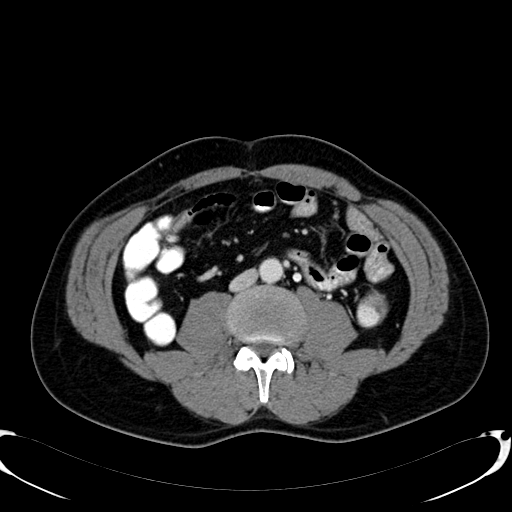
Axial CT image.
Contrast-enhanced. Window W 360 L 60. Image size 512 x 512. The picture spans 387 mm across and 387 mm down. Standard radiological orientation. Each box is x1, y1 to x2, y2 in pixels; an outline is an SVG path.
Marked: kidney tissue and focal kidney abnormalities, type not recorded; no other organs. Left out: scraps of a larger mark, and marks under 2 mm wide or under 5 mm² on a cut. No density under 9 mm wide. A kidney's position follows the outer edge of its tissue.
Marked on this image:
No kidney is on this slice, which lies about 3 cm below the level of the kidney.